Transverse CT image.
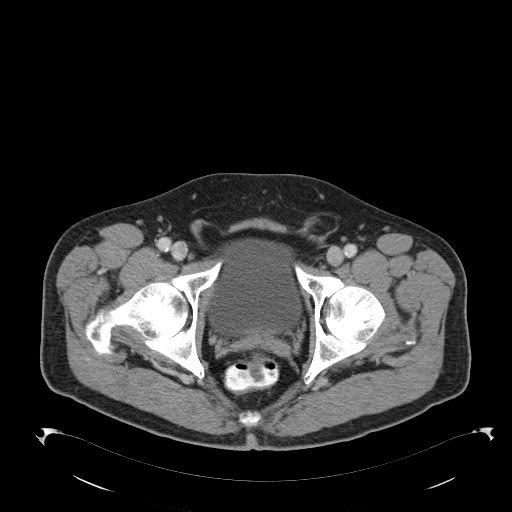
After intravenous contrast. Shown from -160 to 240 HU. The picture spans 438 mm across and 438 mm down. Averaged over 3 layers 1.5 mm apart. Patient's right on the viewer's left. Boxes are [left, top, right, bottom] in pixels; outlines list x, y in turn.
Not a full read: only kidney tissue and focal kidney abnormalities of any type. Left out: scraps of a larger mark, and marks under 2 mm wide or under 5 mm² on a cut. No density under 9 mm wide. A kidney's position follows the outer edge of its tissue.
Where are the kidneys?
This slice is about 16 cm below the level of the kidneys and shows no kidney.
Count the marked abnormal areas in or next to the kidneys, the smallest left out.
None.